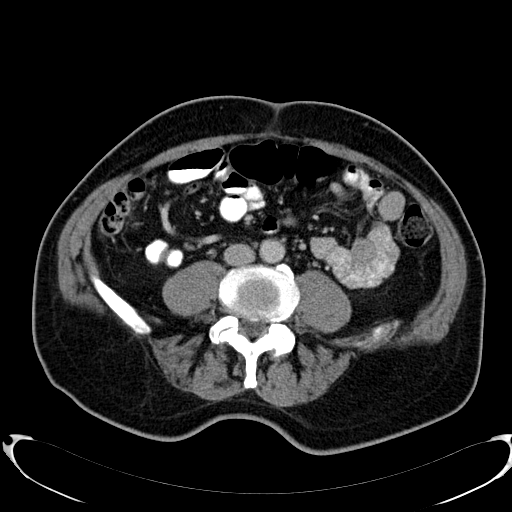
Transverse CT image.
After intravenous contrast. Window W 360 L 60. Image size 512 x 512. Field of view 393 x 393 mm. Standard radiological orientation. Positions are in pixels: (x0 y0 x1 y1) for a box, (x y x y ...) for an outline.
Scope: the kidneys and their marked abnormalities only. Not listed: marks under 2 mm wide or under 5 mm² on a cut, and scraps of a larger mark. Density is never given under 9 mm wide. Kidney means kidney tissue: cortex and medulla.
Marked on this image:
This slice is less than 3 cm below the level of the kidneys and shows no kidney.